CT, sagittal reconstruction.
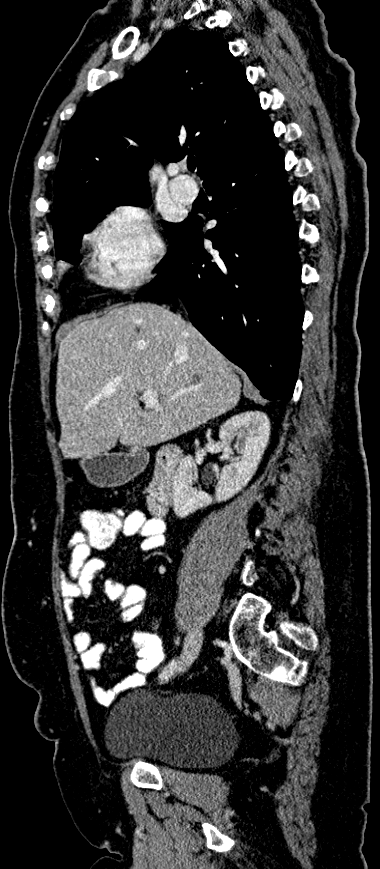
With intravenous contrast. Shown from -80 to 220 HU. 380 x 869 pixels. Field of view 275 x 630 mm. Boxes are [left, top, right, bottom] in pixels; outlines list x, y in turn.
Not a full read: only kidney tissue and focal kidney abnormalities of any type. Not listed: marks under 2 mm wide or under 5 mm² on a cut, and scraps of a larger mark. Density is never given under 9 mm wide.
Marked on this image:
Right kidney [169, 409, 274, 520].
No focal abnormality is marked in the right kidney on this image.